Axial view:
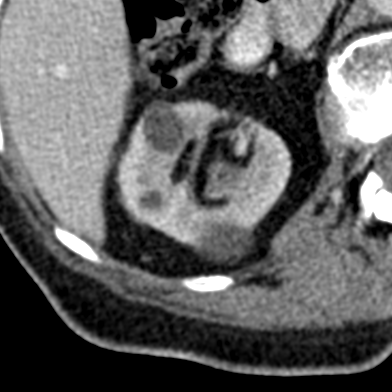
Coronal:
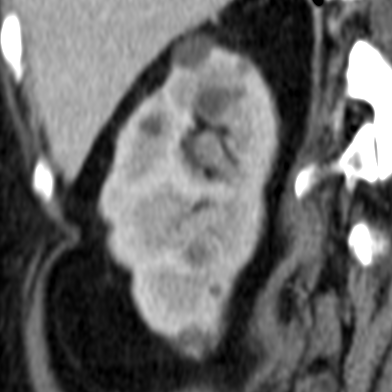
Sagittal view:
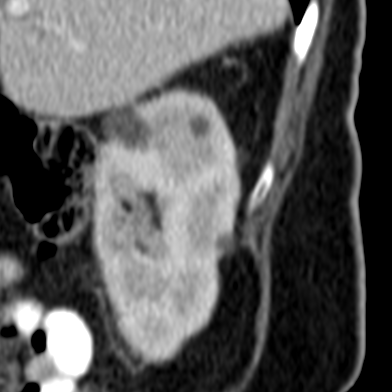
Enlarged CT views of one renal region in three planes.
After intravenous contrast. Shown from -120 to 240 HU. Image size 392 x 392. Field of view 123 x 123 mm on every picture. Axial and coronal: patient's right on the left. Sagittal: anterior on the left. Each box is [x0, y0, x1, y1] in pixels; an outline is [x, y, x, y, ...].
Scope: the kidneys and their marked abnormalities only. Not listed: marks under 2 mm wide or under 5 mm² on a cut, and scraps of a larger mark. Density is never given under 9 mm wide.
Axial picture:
Right kidney tissue: in two parts, outline [139, 125, 143, 125, 145, 137, 153, 148, 160, 152, 177, 153, 175, 160, 175, 178, 177, 180, 183, 180, 188, 185, 190, 199, 198, 207, 205, 210, 224, 210, 233, 202, 233, 187, 237, 174, 254, 157, 252, 156, 254, 140, 257, 133, 266, 126, 274, 129, 276, 138, 282, 142, 282, 146, 290, 154, 291, 174, 284, 184, 282, 196, 267, 209, 267, 213, 256, 223, 251, 233, 236, 227, 230, 227, 227, 223, 215, 225, 199, 243, 199, 249, 195, 250, 186, 244, 180, 244, 172, 240, 158, 231, 154, 231, 126, 207, 124, 192, 120, 190, 120, 171, 124, 169, 124, 159, 126, 153, 130, 150, 130, 140] and [169, 99, 222, 144].
[{"finding": "abnormality", "kidney": "right", "site": "lateral part", "size": "7 x 6 mm", "location": "[139, 188, 164, 210]"},
{"finding": "abnormality", "kidney": "right", "site": "anterolateral part", "size": "17 x 13 mm", "density": "about 10 HU inside, near water density, darker than the nearby kidney tissue (about 105 HU)", "location": "[141, 101, 188, 156]"},
{"finding": "abnormality", "kidney": "right", "site": "posterior part", "size": "18 x 13 mm", "density": "about 15 HU inside, close to water in density", "location": "[197, 221, 256, 263]"}]
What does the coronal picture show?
Right kidney tissue: outline [214, 40, 224, 48, 236, 49, 241, 52, 240, 67, 243, 71, 256, 64, 259, 66, 263, 83, 273, 106, 277, 134, 273, 159, 262, 195, 262, 222, 252, 253, 226, 299, 225, 309, 214, 347, 211, 351, 207, 351, 204, 349, 194, 349, 193, 345, 195, 343, 192, 341, 185, 341, 180, 348, 174, 347, 154, 331, 144, 319, 134, 293, 130, 273, 114, 256, 111, 236, 104, 214, 104, 194, 117, 143, 129, 118, 135, 113, 139, 105, 164, 82, 173, 65, 195, 71, 206, 58, 210, 51, 211, 43].
[{"finding": "abnormality", "kidney": "right", "site": "lateral upper third", "size": "6 x 6 mm", "location": "[140, 114, 164, 137]"},
{"finding": "abnormality", "kidney": "right", "site": "upper third", "size": "14 x 11 mm", "location": "[170, 33, 214, 73]"},
{"finding": "abnormality", "kidney": "right", "notes": "seen only at its margin on this cut", "location": "[180, 336, 201, 349]"},
{"finding": "abnormality", "kidney": "right", "size": "7 x 7 mm", "location": "[185, 240, 210, 267]"},
{"finding": "abnormality", "kidney": "right", "notes": "only its edge is cut here", "location": "[194, 86, 236, 124]"},
{"finding": "abnormality", "kidney": "right", "notes": "under 5 mm on this cut", "location": "[206, 286, 223, 299]"},
{"finding": "abnormality", "kidney": "right", "site": "medial upper third", "size": "6 x 4 mm", "location": "[236, 52, 255, 74]"}]
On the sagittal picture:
Right kidney tissue: outline [178, 91, 198, 92, 207, 97, 216, 106, 229, 129, 233, 144, 238, 165, 239, 197, 233, 219, 233, 230, 231, 233, 222, 237, 217, 243, 217, 247, 220, 251, 218, 288, 209, 321, 177, 348, 178, 353, 176, 355, 170, 358, 155, 359, 137, 351, 127, 336, 110, 299, 97, 254, 95, 230, 96, 175, 102, 145, 105, 141, 117, 138, 133, 147, 136, 147, 145, 141, 148, 133, 147, 127, 133, 108, 157, 96].
[{"finding": "abnormality", "kidney": "right", "site": "anterior part", "size": "16 x 12 mm", "location": "[102, 104, 151, 150]"},
{"finding": "abnormality", "kidney": "right", "site": "upper third", "size": "6 x 6 mm", "location": "[189, 114, 210, 137]"},
{"finding": "abnormality", "kidney": "right", "site": "posterior middle third", "size": "7 x 6 mm", "location": "[214, 231, 238, 257]"}]
Axial [139, 188, 164, 210], coronal [140, 114, 164, 137] and sagittal [189, 114, 210, 137] show the same abnormality: right kidney, lateral upper third, 7 mm wide, 6 mm deep and 6 mm tall on these cuts.